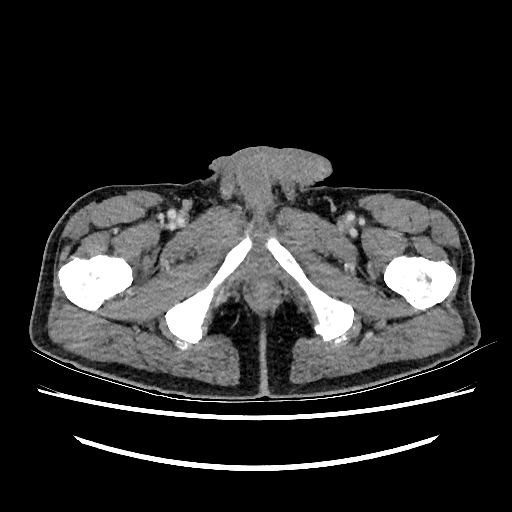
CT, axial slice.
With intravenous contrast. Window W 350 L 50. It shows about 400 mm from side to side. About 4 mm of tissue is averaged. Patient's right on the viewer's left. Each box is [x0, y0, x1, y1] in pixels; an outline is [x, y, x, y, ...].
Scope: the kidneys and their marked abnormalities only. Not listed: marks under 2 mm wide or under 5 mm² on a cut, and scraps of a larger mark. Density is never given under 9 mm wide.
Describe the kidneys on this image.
No kidney is on this slice, which lies about 21 cm below the level of the kidneys.